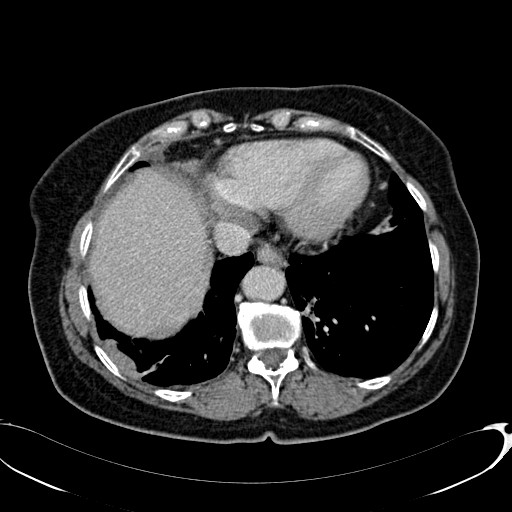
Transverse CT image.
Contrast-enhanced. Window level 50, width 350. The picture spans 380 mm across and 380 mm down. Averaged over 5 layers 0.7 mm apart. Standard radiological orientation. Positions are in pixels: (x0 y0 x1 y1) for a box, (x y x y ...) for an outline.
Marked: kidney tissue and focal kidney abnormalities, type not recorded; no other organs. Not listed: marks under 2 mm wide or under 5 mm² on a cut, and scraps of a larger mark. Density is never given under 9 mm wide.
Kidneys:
This slice is roughly 6 cm above the level of the kidneys and shows no kidney.